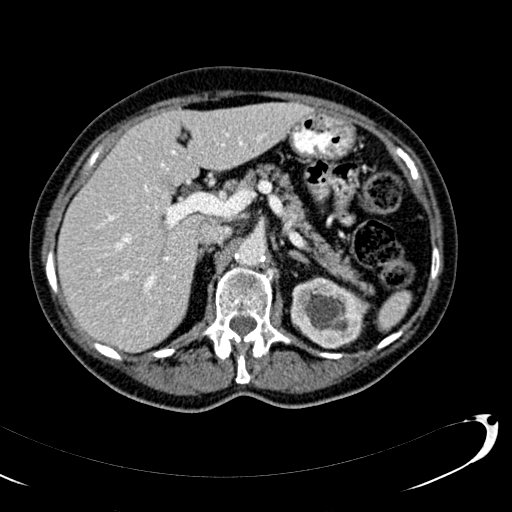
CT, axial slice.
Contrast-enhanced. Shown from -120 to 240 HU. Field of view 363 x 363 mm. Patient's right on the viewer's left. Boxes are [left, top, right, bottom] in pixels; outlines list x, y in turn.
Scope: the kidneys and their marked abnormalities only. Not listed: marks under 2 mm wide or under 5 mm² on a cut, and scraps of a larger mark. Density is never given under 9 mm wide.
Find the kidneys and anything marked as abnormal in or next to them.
No right kidney on this image. The left renal parenchyma is at [288, 276, 370, 350], cut through its upper third.
No focal abnormality is marked in the left kidney on this image.